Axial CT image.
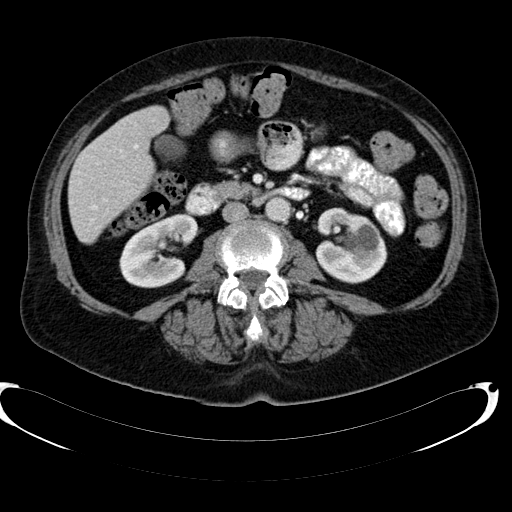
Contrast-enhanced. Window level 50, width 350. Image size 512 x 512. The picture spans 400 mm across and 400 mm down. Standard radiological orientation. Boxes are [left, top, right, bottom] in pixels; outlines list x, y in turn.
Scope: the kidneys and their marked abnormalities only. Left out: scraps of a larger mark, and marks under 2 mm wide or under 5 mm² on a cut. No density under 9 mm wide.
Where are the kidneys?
Right kidney tissue: [118, 212, 200, 290], at the level of its middle third. Left kidney tissue: outline [335, 208, 343, 208, 344, 210, 352, 214, 364, 216, 370, 220, 375, 224, 375, 226, 379, 230, 384, 242, 386, 248, 386, 260, 384, 264, 374, 276, 364, 282, 350, 283, 341, 281, 327, 273, 322, 268, 319, 263, 319, 260, 316, 257, 316, 250, 324, 242, 333, 243, 343, 248, 344, 250, 353, 253, 370, 252, 376, 249, 378, 246, 379, 241, 375, 232, 365, 225, 362, 226, 356, 232, 346, 232, 346, 229, 342, 226, 333, 225, 330, 228, 332, 229, 331, 232, 328, 234, 321, 233, 319, 230, 319, 220, 321, 215, 325, 211].
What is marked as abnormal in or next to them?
Focal abnormality of the left kidney, anterolateral part, 26 x 21 mm, outline [363, 225, 369, 226, 375, 231, 379, 240, 377, 249, 375, 249, 371, 252, 364, 252, 363, 253, 356, 253, 354, 251, 348, 251, 346, 249, 345, 244, 348, 233, 351, 231, 355, 232]; average density 15 HU, darker than the nearby kidney tissue (about 115 HU).
No focal abnormality is recorded in the right kidney on this cut.